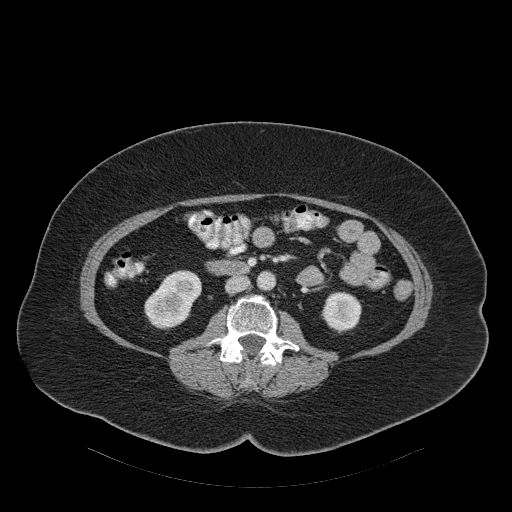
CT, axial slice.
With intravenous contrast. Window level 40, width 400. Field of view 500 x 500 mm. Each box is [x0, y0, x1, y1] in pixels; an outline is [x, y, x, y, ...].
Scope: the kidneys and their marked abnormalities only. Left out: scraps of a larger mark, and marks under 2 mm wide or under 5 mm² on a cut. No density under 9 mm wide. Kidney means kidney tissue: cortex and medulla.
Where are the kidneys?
The right renal parenchyma is at [144, 269, 203, 328]; the slice crosses its lower pole. The left renal parenchyma is at [322, 292, 363, 332], at the level of its lower pole.
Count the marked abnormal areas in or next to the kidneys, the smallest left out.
None.
No focal abnormality is marked in either kidney on this image.